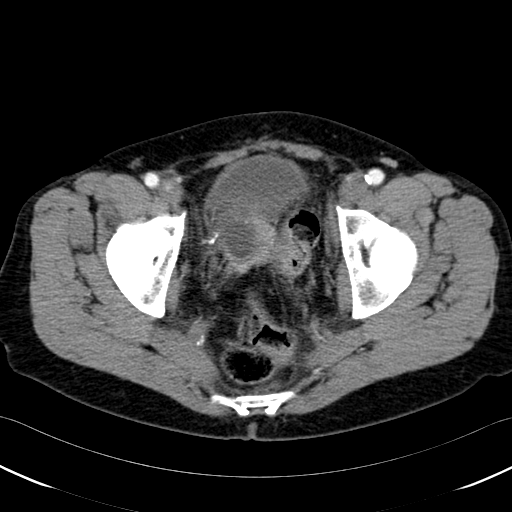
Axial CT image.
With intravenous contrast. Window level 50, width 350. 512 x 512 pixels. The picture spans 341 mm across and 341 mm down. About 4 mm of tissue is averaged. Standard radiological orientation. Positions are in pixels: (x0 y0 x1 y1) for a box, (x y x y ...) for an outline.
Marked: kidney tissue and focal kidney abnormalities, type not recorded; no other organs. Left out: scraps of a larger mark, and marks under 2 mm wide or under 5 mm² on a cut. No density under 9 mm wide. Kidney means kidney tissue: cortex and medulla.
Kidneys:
No kidney is on this slice, which lies about 16 cm below the level of the kidneys.